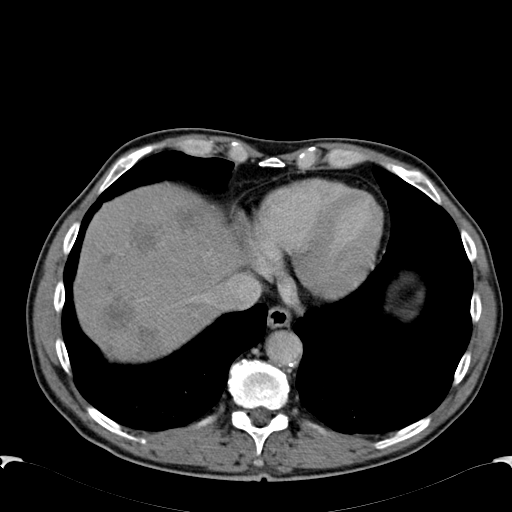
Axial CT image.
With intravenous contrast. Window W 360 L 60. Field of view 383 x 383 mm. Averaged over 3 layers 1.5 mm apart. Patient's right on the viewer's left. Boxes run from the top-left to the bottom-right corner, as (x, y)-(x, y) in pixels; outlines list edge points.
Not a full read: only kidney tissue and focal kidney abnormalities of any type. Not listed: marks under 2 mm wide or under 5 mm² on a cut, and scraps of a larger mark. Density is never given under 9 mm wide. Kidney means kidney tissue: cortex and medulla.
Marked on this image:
No kidney is on this slice, which lies about 4 cm above the level of the kidneys.